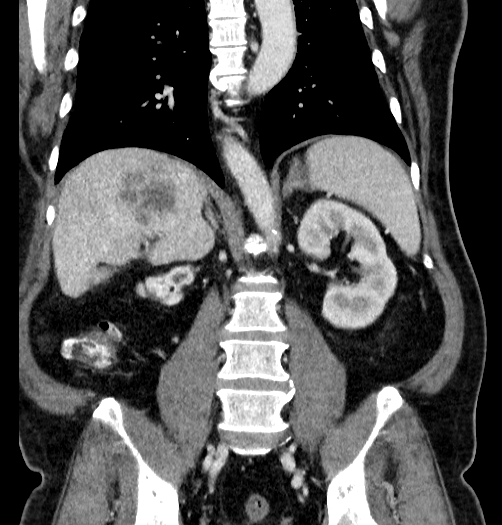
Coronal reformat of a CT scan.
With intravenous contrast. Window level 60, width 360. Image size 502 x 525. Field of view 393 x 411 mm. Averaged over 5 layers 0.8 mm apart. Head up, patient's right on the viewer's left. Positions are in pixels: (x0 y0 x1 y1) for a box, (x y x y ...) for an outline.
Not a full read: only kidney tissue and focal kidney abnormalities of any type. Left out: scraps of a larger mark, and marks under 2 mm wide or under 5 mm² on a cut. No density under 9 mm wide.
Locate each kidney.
There is no right kidney. The left renal parenchyma is at (297 199 399 329).
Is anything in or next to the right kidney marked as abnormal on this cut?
No.
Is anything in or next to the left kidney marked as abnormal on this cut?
No. No abnormality is recorded in the left kidney on this cut.